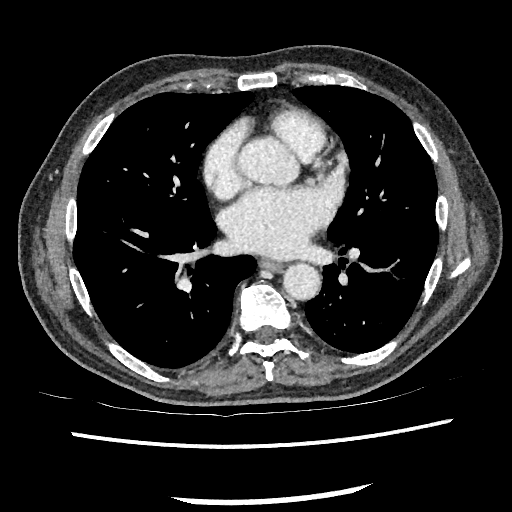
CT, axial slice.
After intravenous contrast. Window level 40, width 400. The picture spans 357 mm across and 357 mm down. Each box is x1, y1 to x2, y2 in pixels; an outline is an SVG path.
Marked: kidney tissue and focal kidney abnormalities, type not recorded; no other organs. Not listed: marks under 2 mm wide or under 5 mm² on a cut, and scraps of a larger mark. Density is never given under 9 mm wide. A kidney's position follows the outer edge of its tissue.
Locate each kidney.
The slice lies above the level of the kidneys, by about 11 cm; no kidney tissue is cut.
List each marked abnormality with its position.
None.